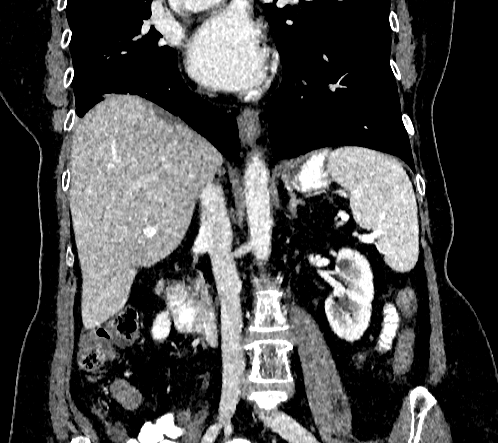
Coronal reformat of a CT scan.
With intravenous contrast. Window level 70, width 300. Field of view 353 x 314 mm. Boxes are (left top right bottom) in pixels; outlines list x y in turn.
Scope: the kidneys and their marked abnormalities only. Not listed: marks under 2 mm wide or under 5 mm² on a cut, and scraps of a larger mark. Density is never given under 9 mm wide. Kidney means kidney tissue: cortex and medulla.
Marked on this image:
Right kidney tissue: (150 311 172 341). Left kidney (323 247 375 343).
- Focal lesion of the left kidney, 9 x 7 mm, at (336 259 351 271).
No focal abnormality is marked in the right kidney on this image.